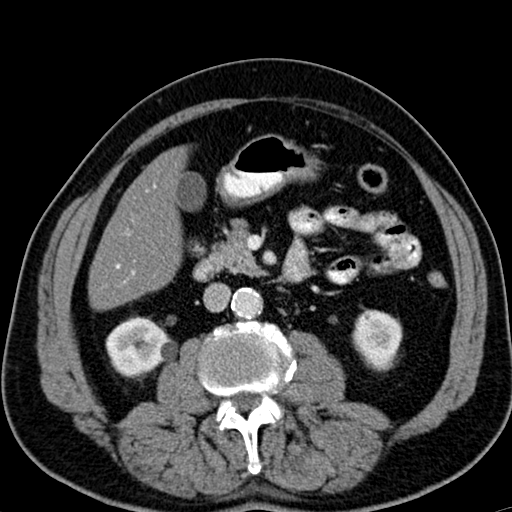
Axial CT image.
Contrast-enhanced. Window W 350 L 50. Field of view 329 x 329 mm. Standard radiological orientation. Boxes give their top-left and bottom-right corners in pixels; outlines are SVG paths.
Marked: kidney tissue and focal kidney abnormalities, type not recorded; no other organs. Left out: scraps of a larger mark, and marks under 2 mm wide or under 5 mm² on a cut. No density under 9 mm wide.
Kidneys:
Right kidney tissue: outline M132 319L150 320L157 327L165 332L171 340L162 349V355L165 361H162L157 367L137 375L124 374L116 369L114 367L112 358L107 350V342L110 335L117 329L118 326Z, at the level of its lower pole. Left kidney tissue: outline M367 311H381L389 314L398 319L397 321L402 328V335L399 341L400 347L395 354L390 368L386 371H379L375 369L355 348L353 342V333L356 320Z, at the level of its lower pole.
1.4 x 1.0 cm abnormality of the right kidney, medial part, at x1=161 y1=340 x2=179 y2=365; mean about 5 HU, close to water in density. Abnormality of the left kidney, at x1=364 y1=314 x2=371 y2=321; under 5 mm on this cut.